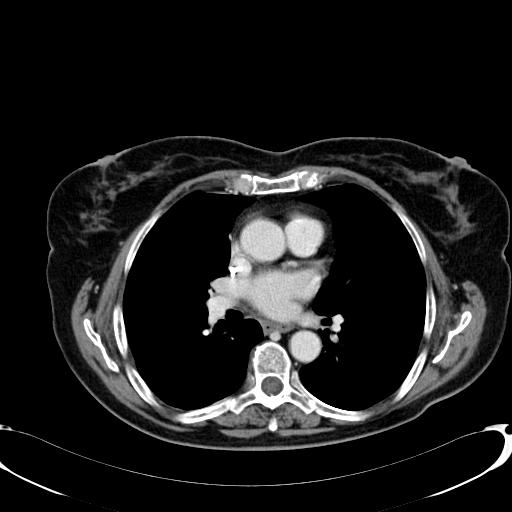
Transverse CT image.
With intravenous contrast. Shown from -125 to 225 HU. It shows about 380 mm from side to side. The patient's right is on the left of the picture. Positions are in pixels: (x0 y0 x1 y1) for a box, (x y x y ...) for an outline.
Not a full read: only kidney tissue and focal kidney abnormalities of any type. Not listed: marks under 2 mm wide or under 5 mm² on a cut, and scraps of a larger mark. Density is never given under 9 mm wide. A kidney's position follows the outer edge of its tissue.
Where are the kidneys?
The slice lies above the level of the kidneys, by roughly 13 cm; no kidney tissue is cut.
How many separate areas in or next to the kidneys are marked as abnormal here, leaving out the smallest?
None.